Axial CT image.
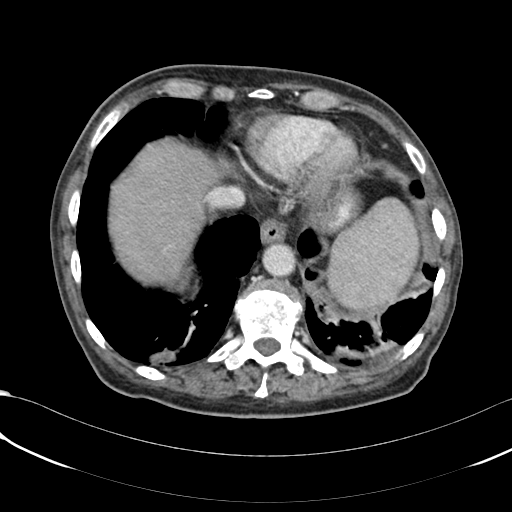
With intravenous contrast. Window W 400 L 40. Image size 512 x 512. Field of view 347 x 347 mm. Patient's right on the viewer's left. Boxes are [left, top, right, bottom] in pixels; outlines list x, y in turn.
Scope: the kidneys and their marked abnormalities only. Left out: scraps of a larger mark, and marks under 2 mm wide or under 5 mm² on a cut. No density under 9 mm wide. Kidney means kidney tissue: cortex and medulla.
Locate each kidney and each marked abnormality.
No kidney is on this slice, which lies roughly 3 cm above the level of the kidneys.